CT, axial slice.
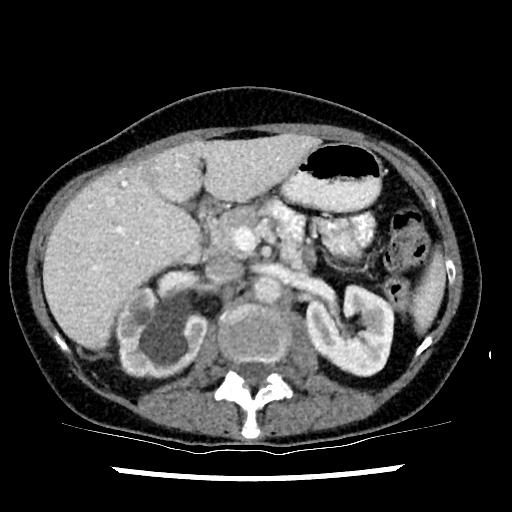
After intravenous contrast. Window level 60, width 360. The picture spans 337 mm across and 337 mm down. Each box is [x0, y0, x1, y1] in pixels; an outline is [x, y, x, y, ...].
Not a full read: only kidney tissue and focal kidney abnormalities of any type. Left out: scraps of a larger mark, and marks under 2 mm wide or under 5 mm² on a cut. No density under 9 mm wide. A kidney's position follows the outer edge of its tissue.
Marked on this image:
Right kidney [115, 287, 209, 380]. The left renal parenchyma is at [305, 284, 397, 379], at the level of its interpolar region.
No focal abnormality is marked in either kidney on this image.